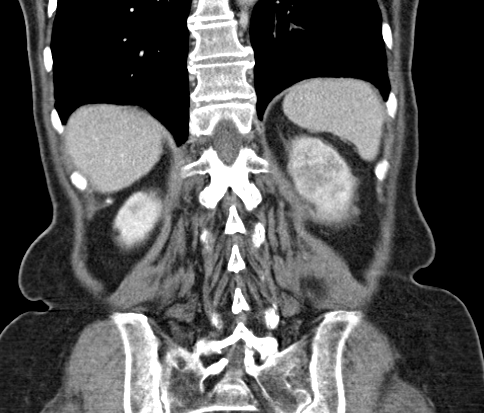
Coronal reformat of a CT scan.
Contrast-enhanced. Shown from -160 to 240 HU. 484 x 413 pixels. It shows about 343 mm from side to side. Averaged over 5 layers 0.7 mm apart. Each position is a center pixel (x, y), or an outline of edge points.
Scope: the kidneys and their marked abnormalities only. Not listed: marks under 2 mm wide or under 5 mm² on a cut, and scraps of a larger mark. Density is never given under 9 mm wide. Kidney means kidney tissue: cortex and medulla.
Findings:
Right kidney tissue: outline (139, 191) (154, 191) (161, 203) (161, 209) (153, 228) (144, 240) (138, 244) (127, 247) (119, 241) (119, 233) (115, 229) (114, 222) (119, 210) (126, 201) (133, 194). Left kidney tissue: outline (303, 136) (313, 137) (320, 140) (324, 144) (331, 146) (344, 160) (353, 177) (356, 180) (356, 188) (354, 191) (354, 197) (352, 202) (353, 210) (347, 219) (344, 221) (325, 221) (317, 218) (315, 216) (315, 208) (299, 193) (296, 188) (289, 171) (289, 162) (291, 159) (292, 148) (297, 138).
No focal abnormality is marked in either kidney on this image.